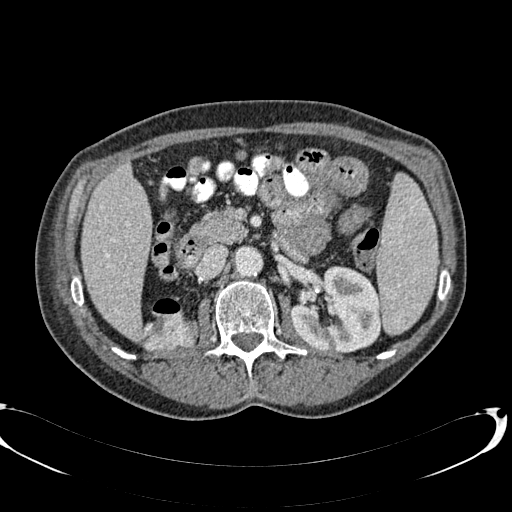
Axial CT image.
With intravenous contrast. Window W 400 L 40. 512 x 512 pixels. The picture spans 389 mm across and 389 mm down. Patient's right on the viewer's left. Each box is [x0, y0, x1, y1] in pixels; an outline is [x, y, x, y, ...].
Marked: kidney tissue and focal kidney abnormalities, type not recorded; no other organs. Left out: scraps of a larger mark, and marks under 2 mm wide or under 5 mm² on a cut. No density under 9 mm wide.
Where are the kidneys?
The right renal fossa holds no kidney. Left kidney [290, 265, 382, 355], cut through its interpolar region.
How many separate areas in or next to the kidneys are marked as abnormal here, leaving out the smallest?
One.
- Lesion of the left kidney, posterior part, 0.8 x 0.6 cm, at [327, 340, 336, 352].